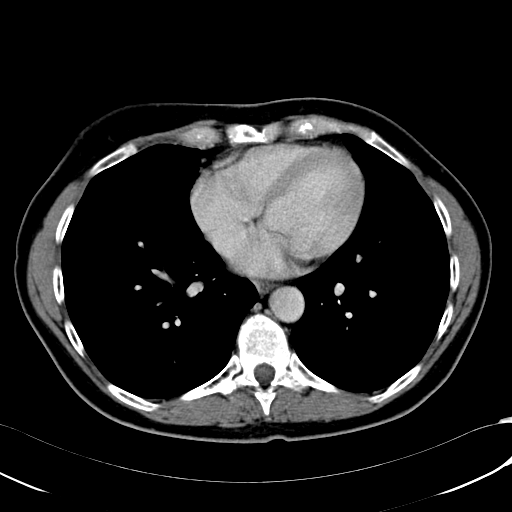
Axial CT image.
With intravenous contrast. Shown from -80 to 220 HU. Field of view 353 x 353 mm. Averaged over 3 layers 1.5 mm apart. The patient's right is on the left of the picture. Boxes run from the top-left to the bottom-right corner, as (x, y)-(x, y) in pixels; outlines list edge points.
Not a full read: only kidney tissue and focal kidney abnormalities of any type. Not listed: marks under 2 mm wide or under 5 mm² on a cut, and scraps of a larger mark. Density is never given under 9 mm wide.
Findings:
The slice lies above the level of the kidneys, by about 8 cm; no kidney tissue is cut.